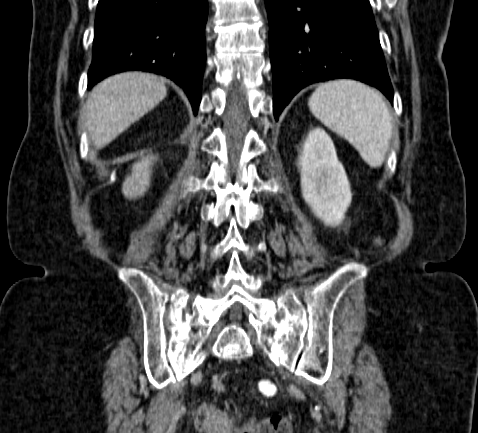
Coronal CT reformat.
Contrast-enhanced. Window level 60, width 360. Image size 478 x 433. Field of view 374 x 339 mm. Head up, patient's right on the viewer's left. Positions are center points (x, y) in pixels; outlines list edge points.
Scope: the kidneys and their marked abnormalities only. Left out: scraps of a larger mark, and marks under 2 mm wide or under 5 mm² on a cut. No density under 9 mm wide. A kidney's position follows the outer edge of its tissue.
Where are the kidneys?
Right kidney tissue: outline (149, 157) (158, 159) (150, 167) (151, 168) (151, 184) (141, 197) (136, 197) (134, 199) (125, 199) (123, 192) (123, 184) (125, 180) (129, 177) (131, 170) (141, 159) (147, 159). Left kidney tissue: outline (314, 128) (321, 128) (331, 138) (332, 143) (336, 149) (337, 158) (344, 167) (346, 175) (350, 182) (351, 201) (349, 208) (346, 212) (345, 218) (341, 224) (326, 224) (319, 216) (317, 216) (314, 213) (312, 208) (305, 201) (305, 198) (301, 191) (300, 151) (304, 144) (306, 136).
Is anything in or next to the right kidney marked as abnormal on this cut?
No. No focal lesion is recorded in the right kidney on this cut.
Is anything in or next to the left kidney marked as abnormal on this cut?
No. The left kidney shows no marked focal lesion here.